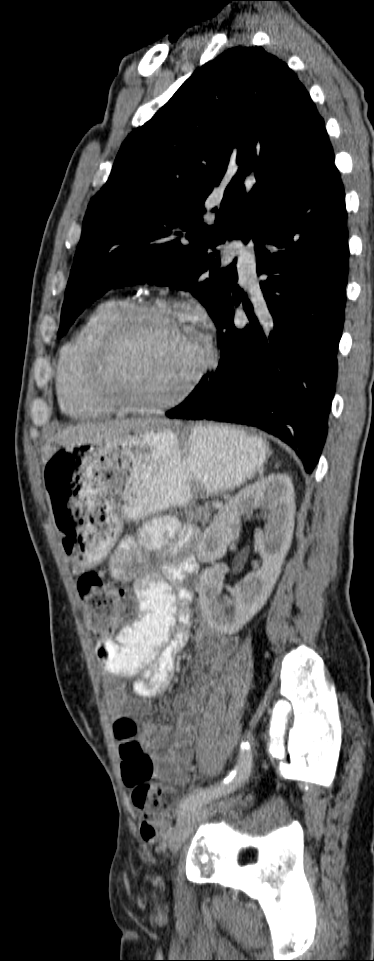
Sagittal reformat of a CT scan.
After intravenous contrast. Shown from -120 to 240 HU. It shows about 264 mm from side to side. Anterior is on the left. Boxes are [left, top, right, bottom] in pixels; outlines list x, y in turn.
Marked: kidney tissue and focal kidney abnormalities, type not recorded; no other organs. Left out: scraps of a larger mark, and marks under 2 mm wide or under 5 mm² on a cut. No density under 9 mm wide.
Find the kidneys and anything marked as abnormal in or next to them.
The left renal parenchyma is at [193, 471, 297, 636].
- 6 x 6 mm lesion of the left kidney, at [216, 593, 226, 604].
- Lesion of the left kidney, at [224, 604, 235, 616]; only its edge is cut here.